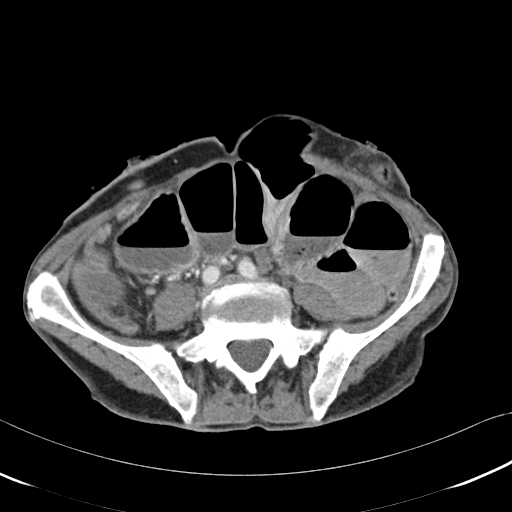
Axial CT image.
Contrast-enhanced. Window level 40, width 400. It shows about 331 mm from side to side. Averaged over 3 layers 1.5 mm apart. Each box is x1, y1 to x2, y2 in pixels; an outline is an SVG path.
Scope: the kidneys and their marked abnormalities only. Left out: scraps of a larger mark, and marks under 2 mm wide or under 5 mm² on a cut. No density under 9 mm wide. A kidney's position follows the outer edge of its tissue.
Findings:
No kidney is on this slice, which lies roughly 9 cm below the level of the kidneys.